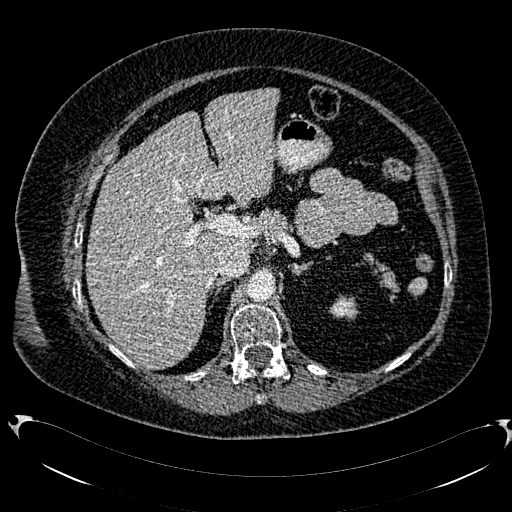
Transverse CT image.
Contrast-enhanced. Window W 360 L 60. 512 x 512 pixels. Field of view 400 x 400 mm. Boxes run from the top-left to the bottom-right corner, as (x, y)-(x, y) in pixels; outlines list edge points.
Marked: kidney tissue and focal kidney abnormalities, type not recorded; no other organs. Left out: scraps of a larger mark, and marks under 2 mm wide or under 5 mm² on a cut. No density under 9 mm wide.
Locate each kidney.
No right kidney on this image. Left kidney tissue: outline (343, 300) (352, 300) (355, 302) (357, 314) (353, 319) (346, 315) (343, 316) (334, 315) (332, 310) (333, 306) (336, 305) (339, 301), at the level of its upper pole.
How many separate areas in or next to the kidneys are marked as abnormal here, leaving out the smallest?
None to list on this cut.